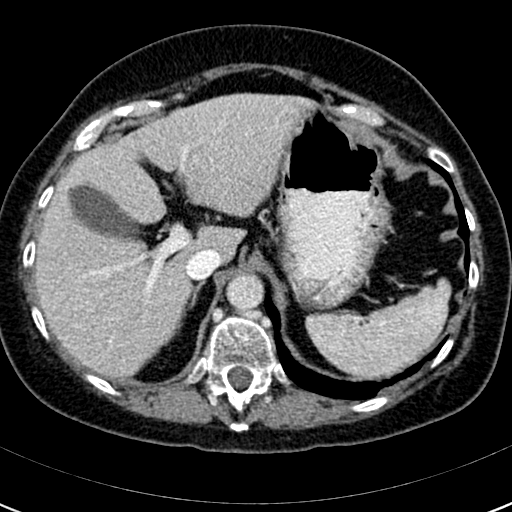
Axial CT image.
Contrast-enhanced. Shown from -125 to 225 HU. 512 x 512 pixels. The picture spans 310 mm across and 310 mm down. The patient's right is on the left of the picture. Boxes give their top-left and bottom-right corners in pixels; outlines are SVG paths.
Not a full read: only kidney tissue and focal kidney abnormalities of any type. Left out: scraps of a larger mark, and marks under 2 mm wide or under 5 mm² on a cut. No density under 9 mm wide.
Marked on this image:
This slice is less than 3 cm above the level of the kidneys and shows no kidney.